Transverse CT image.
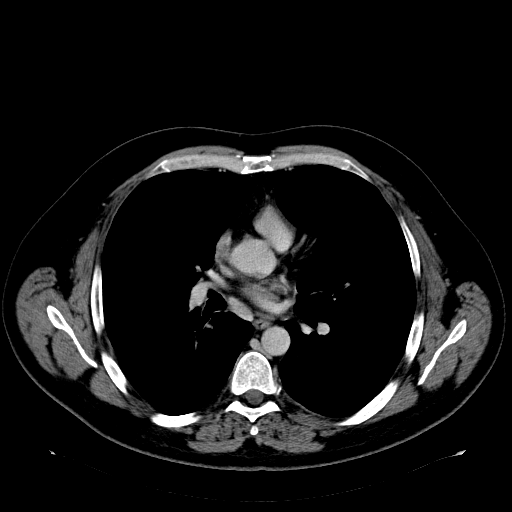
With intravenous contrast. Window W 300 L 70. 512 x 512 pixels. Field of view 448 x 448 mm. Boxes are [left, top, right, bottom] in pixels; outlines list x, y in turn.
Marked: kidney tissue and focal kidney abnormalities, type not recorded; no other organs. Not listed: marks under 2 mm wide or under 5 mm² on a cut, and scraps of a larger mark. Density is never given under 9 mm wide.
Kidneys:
No kidney is on this slice, which lies roughly 14 cm above the level of the kidneys.